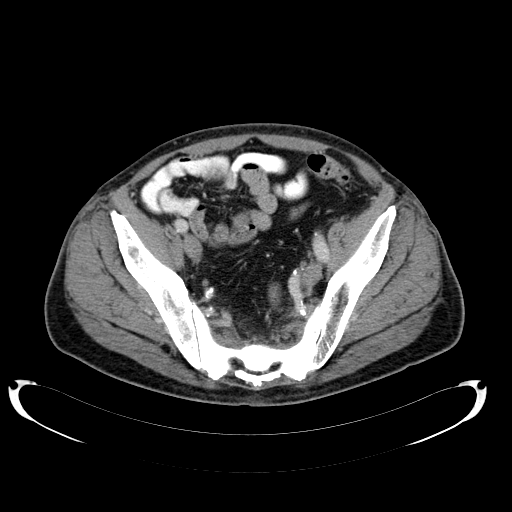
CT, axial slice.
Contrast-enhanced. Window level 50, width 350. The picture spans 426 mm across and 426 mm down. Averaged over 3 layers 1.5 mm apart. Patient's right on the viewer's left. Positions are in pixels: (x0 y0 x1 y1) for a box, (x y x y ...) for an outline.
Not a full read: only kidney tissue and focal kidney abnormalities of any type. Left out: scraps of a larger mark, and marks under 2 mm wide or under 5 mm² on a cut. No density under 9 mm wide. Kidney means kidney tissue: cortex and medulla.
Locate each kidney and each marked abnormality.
No kidney is on this slice, which lies roughly 10 cm below the level of the kidneys.